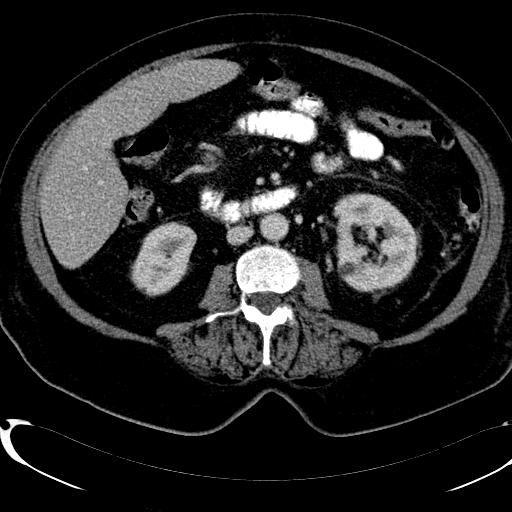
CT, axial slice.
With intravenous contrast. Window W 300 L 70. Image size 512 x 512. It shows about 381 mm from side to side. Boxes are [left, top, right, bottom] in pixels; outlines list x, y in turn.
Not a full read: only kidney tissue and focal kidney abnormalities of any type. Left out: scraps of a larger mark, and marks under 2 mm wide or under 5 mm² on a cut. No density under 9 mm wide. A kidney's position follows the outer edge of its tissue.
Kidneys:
The right renal parenchyma is at [130, 221, 199, 298], cut through its lower third. Left kidney tissue: outline [356, 194, 374, 195, 386, 200, 387, 202, 391, 203, 397, 210, 399, 210, 400, 213, 409, 220, 409, 222, 414, 228, 415, 238, 417, 239, 417, 263, 415, 264, 414, 269, 411, 271, 411, 273, 402, 282, 400, 282, 398, 285, 393, 286, 392, 288, 375, 290, 374, 292, 360, 292, 359, 290, 353, 289, 343, 280, 344, 276, 350, 274, 355, 269, 355, 268, 350, 263, 346, 263, 339, 267, 339, 258, 337, 257, 337, 239, 339, 238, 339, 236, 337, 235, 337, 226, 339, 225, 339, 219, 337, 218, 335, 207, 341, 199, 346, 198, 349, 195].
Abnormality of the right kidney, at [141, 287, 147, 294]; smaller than 5 mm in this plane. Abnormality of the left kidney, posteromedial part, 14 x 9 mm, at [336, 262, 356, 277]; average density 20 HU, close to water in density.
Impression: two marked abnormalities on this image.